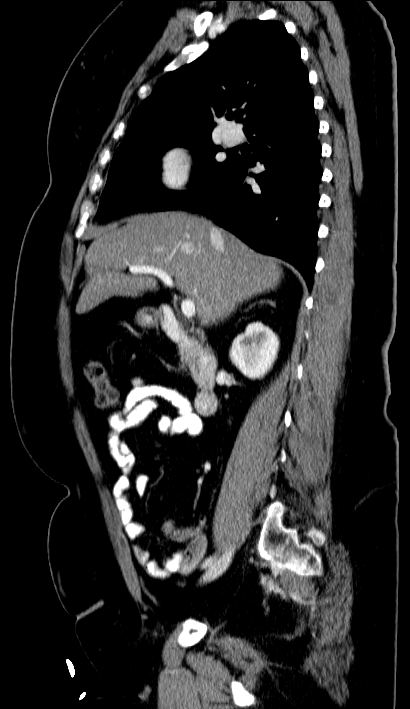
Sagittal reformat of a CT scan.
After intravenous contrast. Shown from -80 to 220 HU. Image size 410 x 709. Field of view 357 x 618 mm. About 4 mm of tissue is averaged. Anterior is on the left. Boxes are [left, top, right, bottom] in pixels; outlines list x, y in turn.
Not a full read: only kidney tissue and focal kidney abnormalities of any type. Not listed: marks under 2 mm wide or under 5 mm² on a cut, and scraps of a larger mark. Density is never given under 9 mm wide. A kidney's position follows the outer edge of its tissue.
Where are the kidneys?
Right kidney tissue: [229, 319, 281, 381].
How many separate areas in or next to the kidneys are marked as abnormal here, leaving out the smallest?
None to list on this cut.